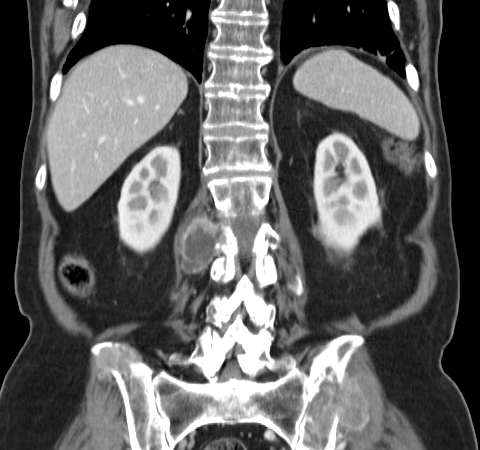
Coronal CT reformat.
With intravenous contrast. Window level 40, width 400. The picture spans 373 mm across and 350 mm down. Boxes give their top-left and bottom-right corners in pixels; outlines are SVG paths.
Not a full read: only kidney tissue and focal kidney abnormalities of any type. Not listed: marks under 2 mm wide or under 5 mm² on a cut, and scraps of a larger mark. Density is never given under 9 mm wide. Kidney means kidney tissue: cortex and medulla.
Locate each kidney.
Right kidney tissue: outline M166 145L174 146L178 149L181 161L178 198L175 204L173 217L169 229L153 247L146 251H136L127 246L120 236L119 231L117 205L119 202L123 183L131 170L151 150L156 147H162Z. Left kidney tissue: outline M332 133H344L348 135L366 157L371 174L375 181L379 205L382 210L381 219L375 223L362 236L358 243L352 249L348 251H341L333 245L326 242V239L323 234L324 231L321 228V221L314 196L315 166L318 144L325 137Z.
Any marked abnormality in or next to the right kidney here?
None to list on this cut.
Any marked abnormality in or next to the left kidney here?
Yes. Left renal focal lesion, at x1=310 y1=219 x2=325 y2=241; only its edge is cut here. Left renal focal lesion, at x1=377 y1=223 x2=384 y2=230; seen only at its margin on this cut.